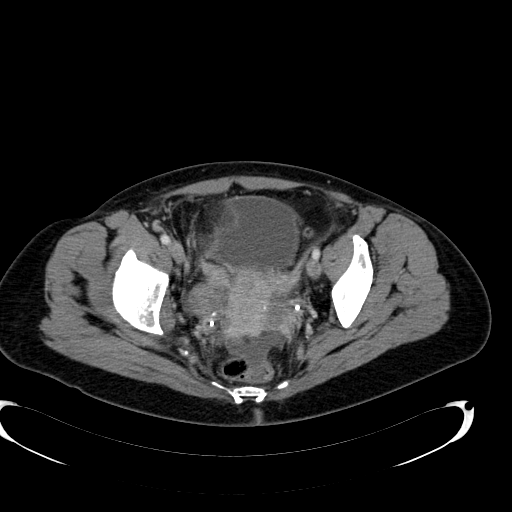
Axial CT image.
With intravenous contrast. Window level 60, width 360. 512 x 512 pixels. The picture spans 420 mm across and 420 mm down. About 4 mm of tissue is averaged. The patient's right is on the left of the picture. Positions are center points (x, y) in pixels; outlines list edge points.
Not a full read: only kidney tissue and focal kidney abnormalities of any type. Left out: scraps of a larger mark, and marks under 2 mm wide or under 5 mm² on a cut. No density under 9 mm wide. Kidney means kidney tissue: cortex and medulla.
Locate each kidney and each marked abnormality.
No kidney is on this slice, which lies roughly 15 cm below the level of the kidneys.